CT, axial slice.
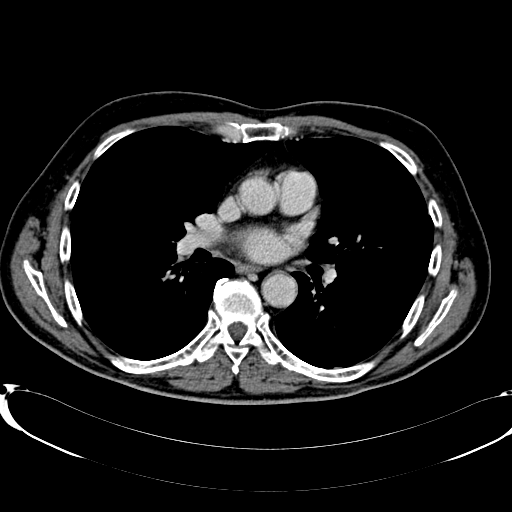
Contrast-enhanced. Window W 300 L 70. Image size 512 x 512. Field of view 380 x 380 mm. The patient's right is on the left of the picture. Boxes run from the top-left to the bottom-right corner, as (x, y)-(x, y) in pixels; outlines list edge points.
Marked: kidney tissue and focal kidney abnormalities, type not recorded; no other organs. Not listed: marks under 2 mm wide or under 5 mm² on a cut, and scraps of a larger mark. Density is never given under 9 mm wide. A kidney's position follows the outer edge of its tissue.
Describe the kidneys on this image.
The slice lies above the level of the kidney, by roughly 18 cm; no kidney tissue is cut.